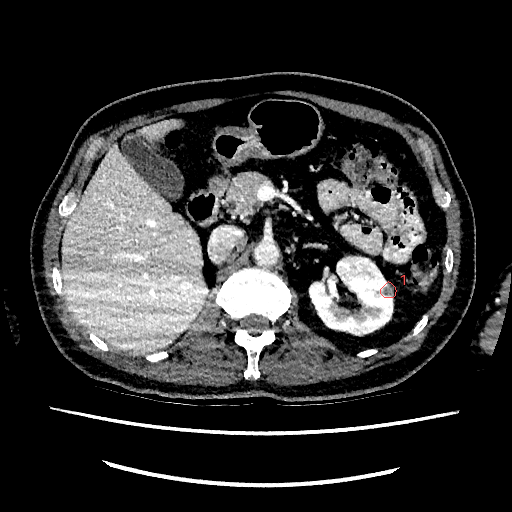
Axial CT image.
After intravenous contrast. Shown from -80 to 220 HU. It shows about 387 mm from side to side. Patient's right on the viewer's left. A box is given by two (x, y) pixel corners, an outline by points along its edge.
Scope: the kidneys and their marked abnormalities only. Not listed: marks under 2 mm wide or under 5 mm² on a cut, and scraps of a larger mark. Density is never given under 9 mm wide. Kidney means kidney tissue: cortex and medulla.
There is no right kidney. Left kidney tissue: outline (347, 256) (365, 257) (374, 262) (387, 282) (387, 286) (382, 290) (382, 293) (385, 296) (393, 296) (393, 314) (390, 320) (376, 331) (367, 333) (362, 336) (354, 336) (354, 334) (329, 328) (325, 325) (318, 315) (309, 293) (310, 285) (314, 281) (321, 281) (325, 283) (329, 294) (336, 300) (341, 307) (349, 309) (358, 308) (362, 301) (351, 290) (350, 286) (340, 279) (336, 271) (337, 262) (341, 258).
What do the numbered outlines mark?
1. Abnormality of the left kidney, lateral part, 10 x 10 mm, about 75 HU inside, darker than the nearby kidney tissue (about 235 HU).